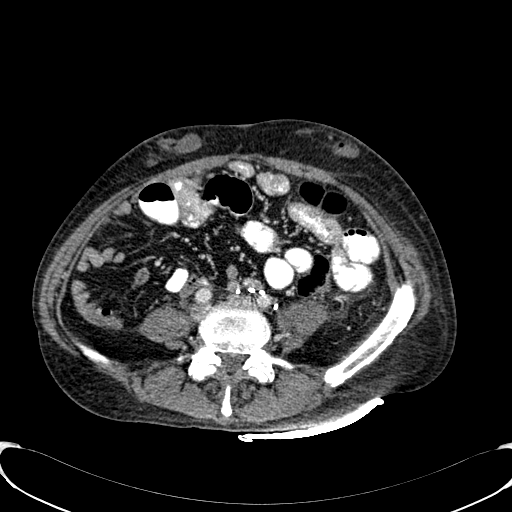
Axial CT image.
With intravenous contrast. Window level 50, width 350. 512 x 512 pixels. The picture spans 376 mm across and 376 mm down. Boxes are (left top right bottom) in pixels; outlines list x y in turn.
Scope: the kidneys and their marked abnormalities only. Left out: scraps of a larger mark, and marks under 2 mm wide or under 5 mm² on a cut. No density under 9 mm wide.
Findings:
No kidney is on this slice, which lies roughly 4 cm below the level of the kidneys.